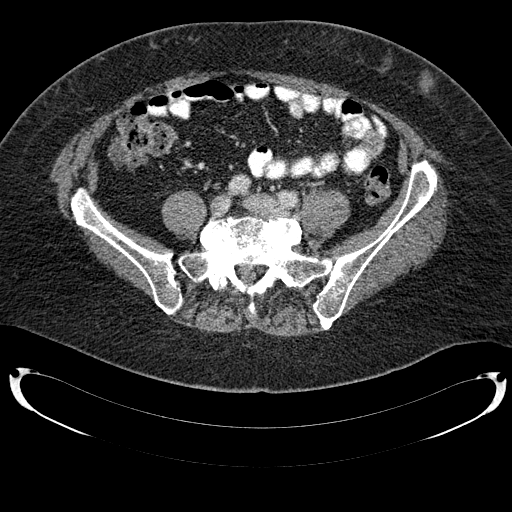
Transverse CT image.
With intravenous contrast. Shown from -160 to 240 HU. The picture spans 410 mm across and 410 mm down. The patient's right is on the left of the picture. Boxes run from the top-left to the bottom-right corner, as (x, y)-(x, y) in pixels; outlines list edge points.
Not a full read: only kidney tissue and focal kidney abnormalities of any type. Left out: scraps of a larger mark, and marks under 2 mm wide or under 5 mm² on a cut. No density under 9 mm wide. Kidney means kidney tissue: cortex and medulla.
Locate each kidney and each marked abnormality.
No kidney is on this slice, which lies roughly 3 cm below the level of the kidney.